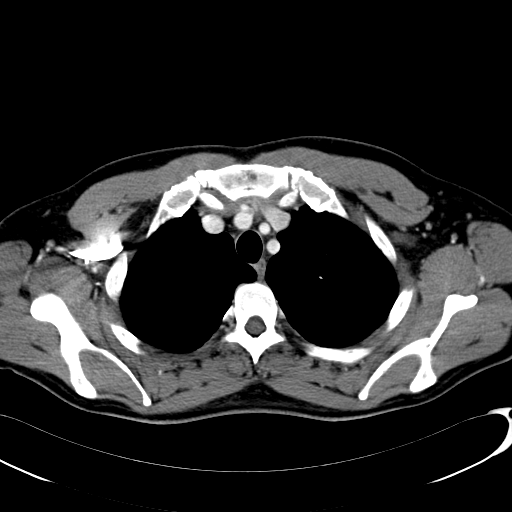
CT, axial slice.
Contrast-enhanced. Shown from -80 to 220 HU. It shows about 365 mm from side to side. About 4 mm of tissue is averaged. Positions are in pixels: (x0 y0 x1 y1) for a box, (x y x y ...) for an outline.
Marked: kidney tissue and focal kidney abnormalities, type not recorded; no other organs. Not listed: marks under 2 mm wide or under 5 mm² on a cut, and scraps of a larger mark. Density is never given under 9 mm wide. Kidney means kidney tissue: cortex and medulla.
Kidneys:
No kidney is on this slice, which lies roughly 24 cm above the level of the kidneys.